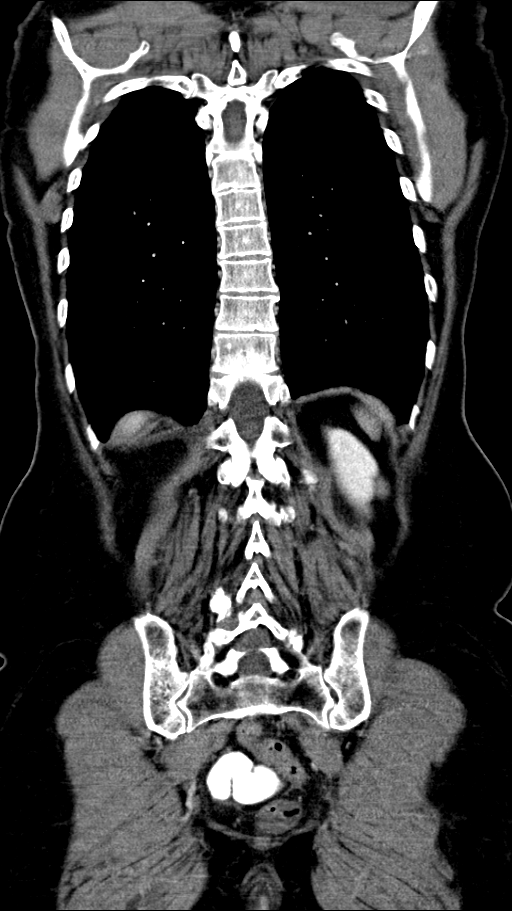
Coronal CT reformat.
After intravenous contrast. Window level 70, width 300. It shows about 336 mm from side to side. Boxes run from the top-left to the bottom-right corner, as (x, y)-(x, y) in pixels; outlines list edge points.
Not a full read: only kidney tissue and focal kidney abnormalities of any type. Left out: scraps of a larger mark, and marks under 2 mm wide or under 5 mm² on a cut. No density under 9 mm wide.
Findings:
The right kidney is not seen on this cut. Left kidney tissue: outline (332, 429) (346, 430) (353, 435) (371, 452) (377, 464) (377, 473) (375, 477) (378, 482) (383, 482) (385, 484) (385, 489) (376, 491) (375, 495) (369, 501) (367, 512) (358, 511) (358, 506) (355, 503) (353, 503) (353, 500) (355, 499) (344, 488) (345, 484) (341, 481) (342, 476) (340, 472) (329, 458) (331, 447) (326, 436).
The left kidney shows no marked abnormality here.